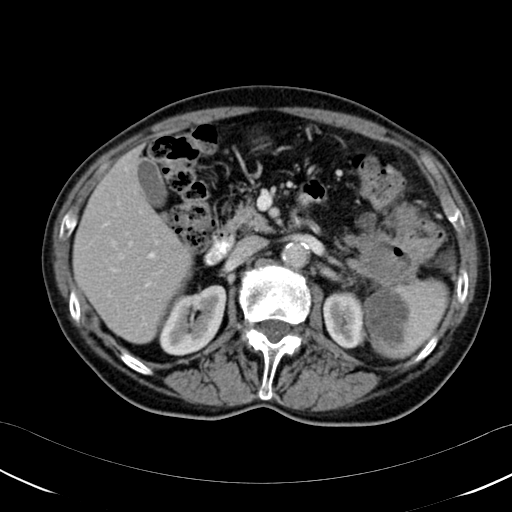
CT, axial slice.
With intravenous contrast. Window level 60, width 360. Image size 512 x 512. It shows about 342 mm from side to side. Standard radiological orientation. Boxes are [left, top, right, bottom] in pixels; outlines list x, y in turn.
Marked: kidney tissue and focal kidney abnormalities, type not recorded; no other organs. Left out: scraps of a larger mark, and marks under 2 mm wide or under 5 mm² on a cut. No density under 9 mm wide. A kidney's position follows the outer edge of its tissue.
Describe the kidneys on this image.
Right kidney tissue: [158, 284, 228, 357]; the slice crosses its upper third. The left renal parenchyma is at [321, 292, 366, 349], cut through its upper third.
No focal abnormality is recorded in either kidney on this cut.